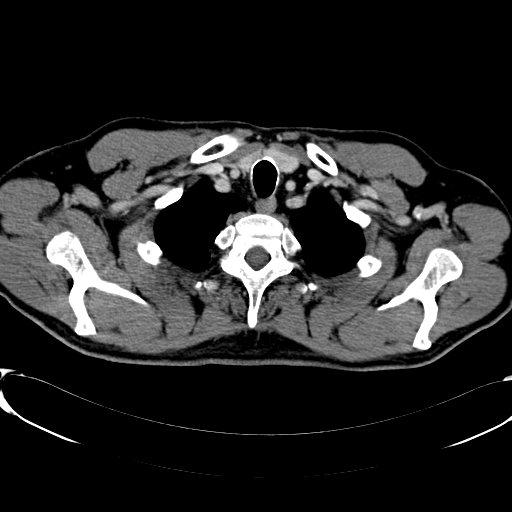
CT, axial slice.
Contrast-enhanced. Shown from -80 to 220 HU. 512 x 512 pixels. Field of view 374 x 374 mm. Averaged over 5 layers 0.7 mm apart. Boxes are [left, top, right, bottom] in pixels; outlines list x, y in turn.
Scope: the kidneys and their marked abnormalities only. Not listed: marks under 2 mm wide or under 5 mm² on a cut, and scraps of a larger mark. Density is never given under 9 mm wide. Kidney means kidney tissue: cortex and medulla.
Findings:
The slice lies above the level of the kidneys, by about 25 cm; no kidney tissue is cut.